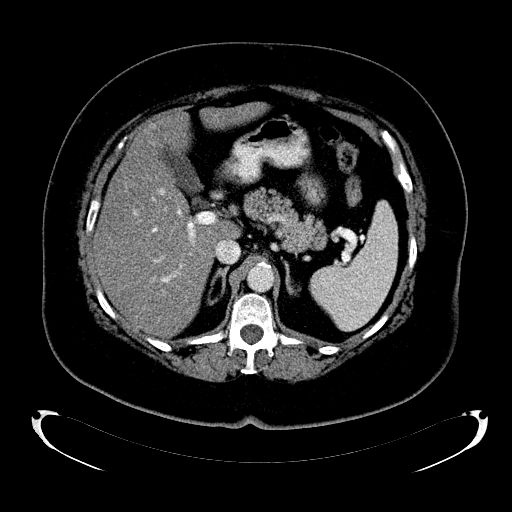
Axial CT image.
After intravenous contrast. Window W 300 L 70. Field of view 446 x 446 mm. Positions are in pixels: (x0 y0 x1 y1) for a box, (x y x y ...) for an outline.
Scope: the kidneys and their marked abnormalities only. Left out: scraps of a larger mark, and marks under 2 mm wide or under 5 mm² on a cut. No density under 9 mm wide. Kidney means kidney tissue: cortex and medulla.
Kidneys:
The slice lies above the level of the kidneys, by less than 3 cm; no kidney tissue is cut.